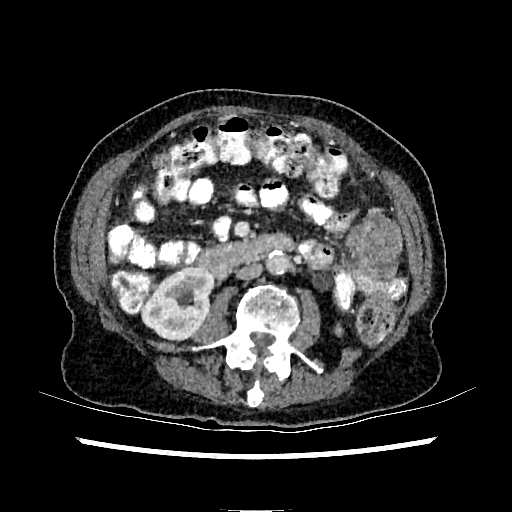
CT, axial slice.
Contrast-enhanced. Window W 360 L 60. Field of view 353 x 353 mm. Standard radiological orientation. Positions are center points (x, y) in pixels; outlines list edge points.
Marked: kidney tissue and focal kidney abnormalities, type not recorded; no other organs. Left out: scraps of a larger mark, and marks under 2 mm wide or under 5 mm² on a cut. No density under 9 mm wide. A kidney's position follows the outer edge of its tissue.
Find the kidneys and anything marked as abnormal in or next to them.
Right kidney tissue: outline (185, 269) (201, 269) (212, 278) (214, 277) (214, 285) (207, 297) (208, 311) (202, 325) (189, 337) (184, 339) (165, 338) (159, 335) (153, 329) (151, 329) (143, 321) (143, 307) (146, 306) (146, 303) (165, 280) (175, 273). Left kidney tissue: center (339, 330).
No focal abnormality is marked in either kidney on this image.